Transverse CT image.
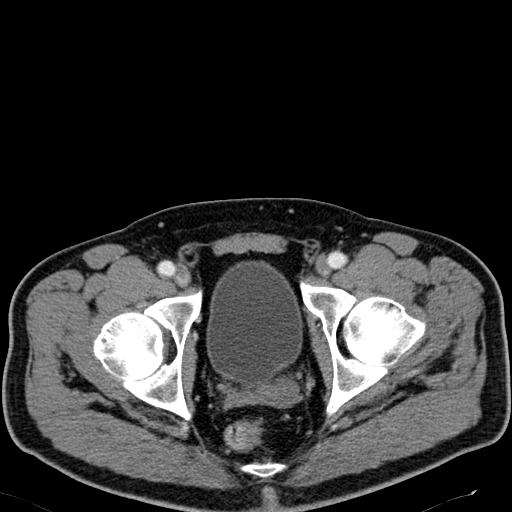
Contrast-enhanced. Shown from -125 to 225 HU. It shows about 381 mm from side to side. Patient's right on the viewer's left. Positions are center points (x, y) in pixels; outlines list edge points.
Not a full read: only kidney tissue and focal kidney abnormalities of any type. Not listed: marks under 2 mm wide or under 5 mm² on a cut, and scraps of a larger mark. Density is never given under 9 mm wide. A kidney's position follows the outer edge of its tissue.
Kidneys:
No kidney is on this slice, which lies about 19 cm below the level of the kidneys.